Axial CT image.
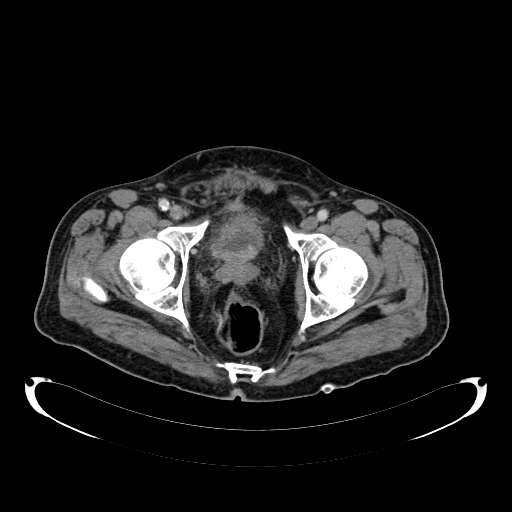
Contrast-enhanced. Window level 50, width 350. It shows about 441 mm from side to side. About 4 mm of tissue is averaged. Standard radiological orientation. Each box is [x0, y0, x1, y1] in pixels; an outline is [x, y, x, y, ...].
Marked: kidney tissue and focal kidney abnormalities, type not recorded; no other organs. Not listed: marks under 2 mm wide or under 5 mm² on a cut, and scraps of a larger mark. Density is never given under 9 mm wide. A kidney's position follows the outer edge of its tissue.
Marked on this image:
No kidney is on this slice, which lies about 11 cm below the level of the kidneys.